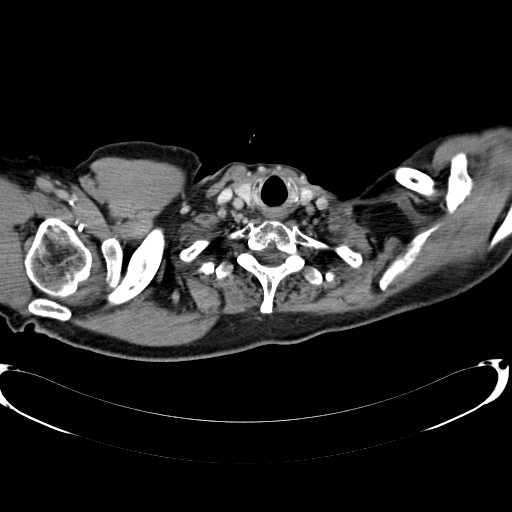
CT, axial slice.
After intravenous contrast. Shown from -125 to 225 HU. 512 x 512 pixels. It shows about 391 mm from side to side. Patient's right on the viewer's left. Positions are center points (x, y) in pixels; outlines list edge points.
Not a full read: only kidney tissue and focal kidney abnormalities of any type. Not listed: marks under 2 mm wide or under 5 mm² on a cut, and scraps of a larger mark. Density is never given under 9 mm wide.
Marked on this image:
No kidney is on this slice, which lies about 30 cm above the level of the kidneys.